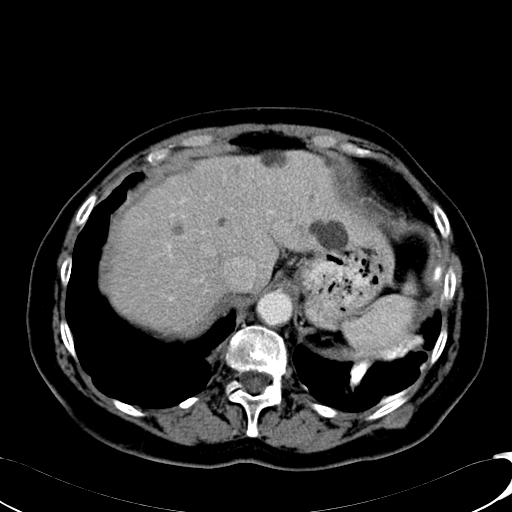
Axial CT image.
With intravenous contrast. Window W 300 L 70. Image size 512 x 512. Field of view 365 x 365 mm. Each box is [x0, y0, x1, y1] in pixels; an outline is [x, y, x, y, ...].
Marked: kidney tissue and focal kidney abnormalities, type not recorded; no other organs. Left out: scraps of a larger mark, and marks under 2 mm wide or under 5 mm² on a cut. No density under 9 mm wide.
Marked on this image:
The slice lies above the level of the kidneys, by less than 3 cm; no kidney tissue is cut.